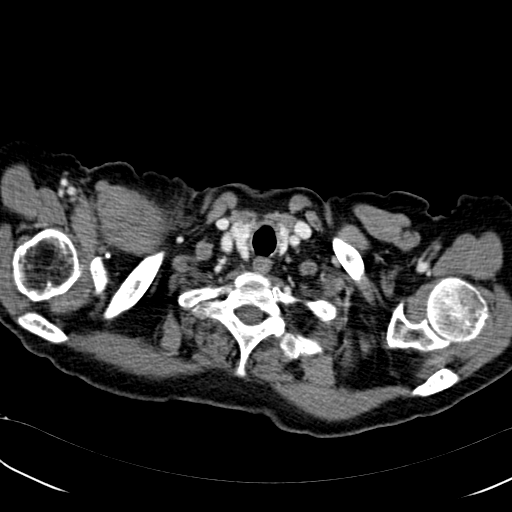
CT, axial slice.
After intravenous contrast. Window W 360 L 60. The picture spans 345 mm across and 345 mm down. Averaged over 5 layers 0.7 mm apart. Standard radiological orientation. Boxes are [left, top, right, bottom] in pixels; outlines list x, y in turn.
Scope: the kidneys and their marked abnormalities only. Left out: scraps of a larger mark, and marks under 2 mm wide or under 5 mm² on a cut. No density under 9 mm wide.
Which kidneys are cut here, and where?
The slice lies above the level of the kidney, by roughly 25 cm; no kidney tissue is cut.
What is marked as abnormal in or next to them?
None.